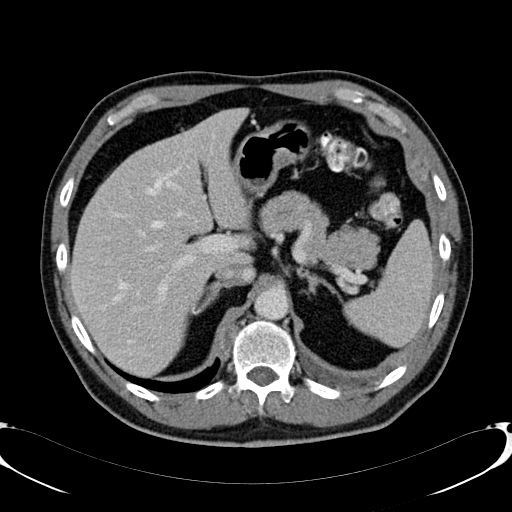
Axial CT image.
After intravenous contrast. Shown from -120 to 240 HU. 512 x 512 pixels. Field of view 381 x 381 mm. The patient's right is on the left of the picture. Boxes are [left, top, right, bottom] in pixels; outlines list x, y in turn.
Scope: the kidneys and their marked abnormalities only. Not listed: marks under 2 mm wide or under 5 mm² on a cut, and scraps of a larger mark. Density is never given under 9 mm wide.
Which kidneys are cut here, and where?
This slice is less than 3 cm above the level of the kidneys and shows no kidney.
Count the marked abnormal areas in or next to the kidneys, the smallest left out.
None.